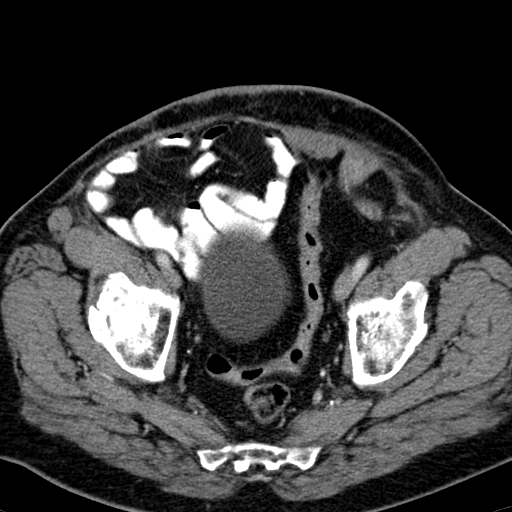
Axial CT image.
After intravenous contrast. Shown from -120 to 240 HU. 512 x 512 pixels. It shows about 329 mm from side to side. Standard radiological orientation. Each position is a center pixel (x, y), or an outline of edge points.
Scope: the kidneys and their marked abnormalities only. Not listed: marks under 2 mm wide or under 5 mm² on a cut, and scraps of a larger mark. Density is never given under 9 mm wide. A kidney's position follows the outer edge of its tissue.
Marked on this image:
No kidney is on this slice, which lies about 12 cm below the level of the kidneys.